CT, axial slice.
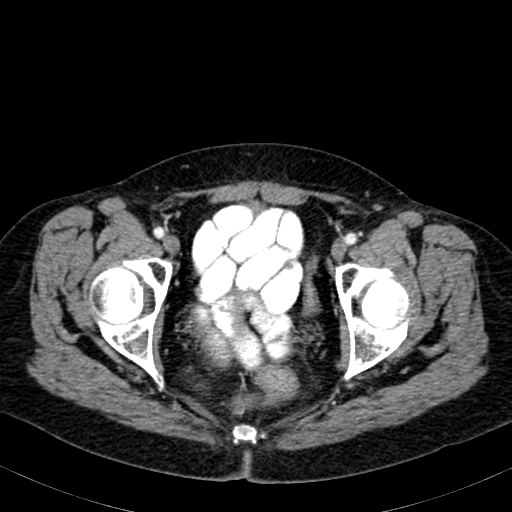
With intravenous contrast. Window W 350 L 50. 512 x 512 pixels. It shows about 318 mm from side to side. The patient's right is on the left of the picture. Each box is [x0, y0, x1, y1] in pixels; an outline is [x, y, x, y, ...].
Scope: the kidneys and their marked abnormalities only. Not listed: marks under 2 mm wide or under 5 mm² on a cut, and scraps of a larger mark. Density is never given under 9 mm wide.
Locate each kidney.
The slice lies below the level of the kidneys, by about 18 cm; no kidney tissue is cut.
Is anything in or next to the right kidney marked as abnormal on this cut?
No.
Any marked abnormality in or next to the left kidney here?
No.